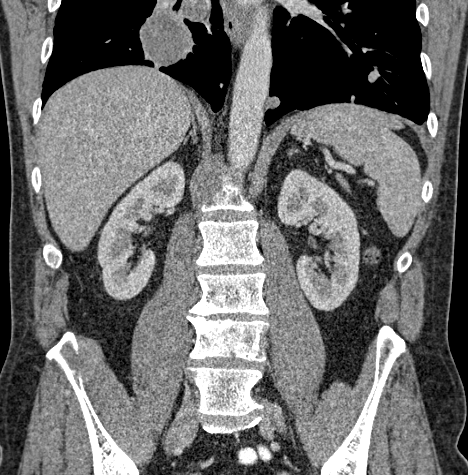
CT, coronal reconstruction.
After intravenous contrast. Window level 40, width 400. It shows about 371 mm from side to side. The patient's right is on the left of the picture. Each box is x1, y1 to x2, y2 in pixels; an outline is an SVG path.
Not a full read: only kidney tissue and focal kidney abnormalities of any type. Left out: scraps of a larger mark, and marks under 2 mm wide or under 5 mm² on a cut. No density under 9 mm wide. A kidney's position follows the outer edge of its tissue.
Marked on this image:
The right renal parenchyma is at x1=95 y1=160 x2=187 y2=303. Left kidney tissue: x1=276 y1=168 x2=362 y2=313.
No focal abnormality is marked in either kidney on this image.